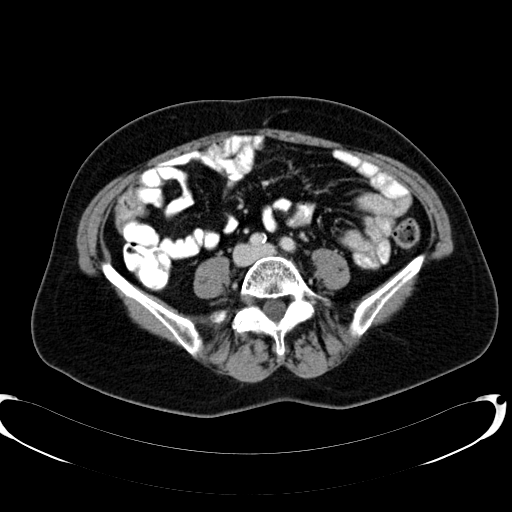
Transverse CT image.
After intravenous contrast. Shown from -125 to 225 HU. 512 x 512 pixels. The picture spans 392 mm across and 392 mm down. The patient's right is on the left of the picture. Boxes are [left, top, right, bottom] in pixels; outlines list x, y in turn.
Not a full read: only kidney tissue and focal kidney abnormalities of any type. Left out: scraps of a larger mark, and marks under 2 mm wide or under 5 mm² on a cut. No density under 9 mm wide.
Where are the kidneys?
This slice is about 3 cm below the level of the kidneys and shows no kidney.
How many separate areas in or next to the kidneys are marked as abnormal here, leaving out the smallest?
None.